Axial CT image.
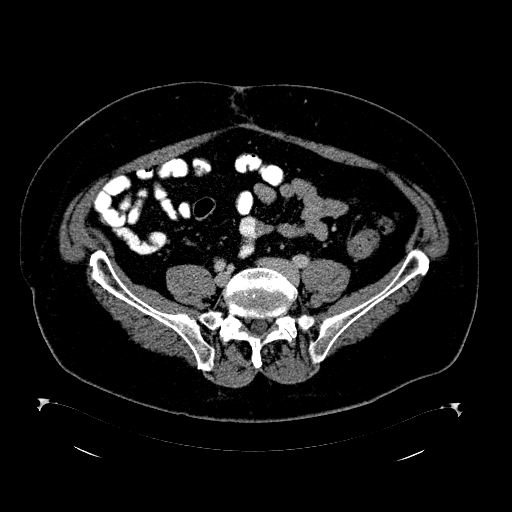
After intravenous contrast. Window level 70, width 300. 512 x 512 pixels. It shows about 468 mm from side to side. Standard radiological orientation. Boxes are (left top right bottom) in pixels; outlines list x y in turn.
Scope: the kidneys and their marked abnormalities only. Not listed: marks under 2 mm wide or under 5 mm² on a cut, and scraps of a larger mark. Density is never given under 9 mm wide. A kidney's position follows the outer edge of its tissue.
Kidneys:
This slice is about 8 cm below the level of the kidneys and shows no kidney.